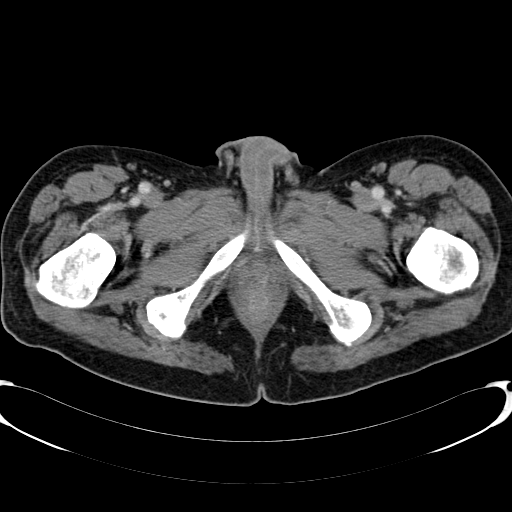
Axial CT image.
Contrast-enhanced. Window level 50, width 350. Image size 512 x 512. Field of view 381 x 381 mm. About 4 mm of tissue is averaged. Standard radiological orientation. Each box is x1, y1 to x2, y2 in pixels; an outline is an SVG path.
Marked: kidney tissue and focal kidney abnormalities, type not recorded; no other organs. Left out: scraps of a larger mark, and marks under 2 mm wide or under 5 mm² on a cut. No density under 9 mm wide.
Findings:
The slice lies below the level of the kidneys, by about 24 cm; no kidney tissue is cut.